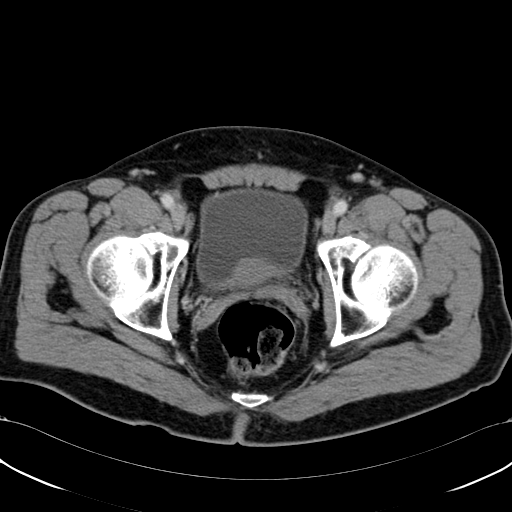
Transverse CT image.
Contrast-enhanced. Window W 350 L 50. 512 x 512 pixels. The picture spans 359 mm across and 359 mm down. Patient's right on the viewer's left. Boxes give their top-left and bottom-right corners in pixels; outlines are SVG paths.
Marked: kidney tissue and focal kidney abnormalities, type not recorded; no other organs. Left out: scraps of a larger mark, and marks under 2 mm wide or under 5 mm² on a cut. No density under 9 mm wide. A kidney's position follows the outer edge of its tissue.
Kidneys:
This slice is roughly 15 cm below the level of the kidneys and shows no kidney.